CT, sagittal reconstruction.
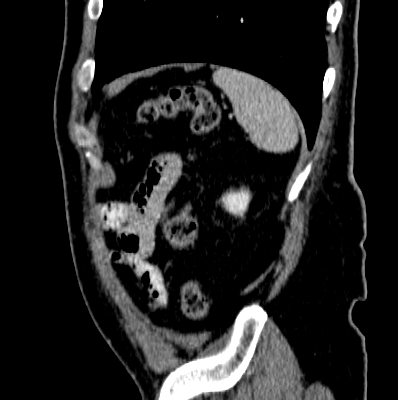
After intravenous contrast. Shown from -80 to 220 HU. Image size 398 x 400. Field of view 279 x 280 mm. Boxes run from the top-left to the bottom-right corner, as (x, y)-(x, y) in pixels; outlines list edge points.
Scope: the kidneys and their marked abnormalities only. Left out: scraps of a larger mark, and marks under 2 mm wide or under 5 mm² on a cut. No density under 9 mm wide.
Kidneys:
The left renal parenchyma is at (218, 186)-(253, 218).
No focal abnormality is marked in the left kidney on this image.